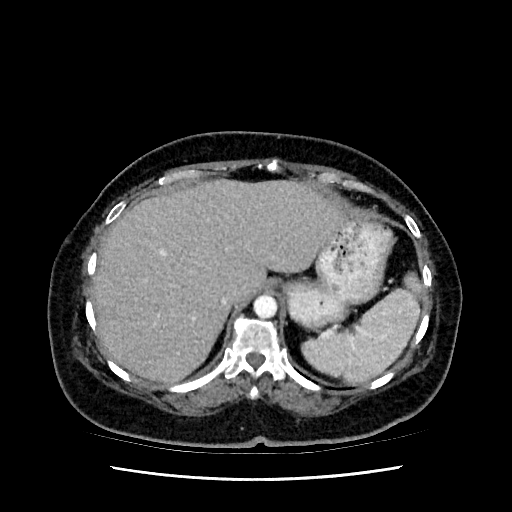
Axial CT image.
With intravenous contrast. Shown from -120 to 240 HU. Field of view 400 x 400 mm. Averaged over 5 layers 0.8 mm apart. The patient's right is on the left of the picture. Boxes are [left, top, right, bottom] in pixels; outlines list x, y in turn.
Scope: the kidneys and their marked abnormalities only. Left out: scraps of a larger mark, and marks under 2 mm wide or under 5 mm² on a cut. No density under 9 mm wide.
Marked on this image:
This slice is less than 3 cm above the level of the kidneys and shows no kidney.